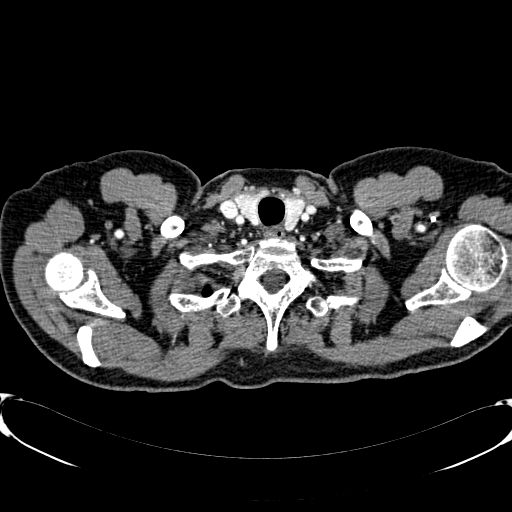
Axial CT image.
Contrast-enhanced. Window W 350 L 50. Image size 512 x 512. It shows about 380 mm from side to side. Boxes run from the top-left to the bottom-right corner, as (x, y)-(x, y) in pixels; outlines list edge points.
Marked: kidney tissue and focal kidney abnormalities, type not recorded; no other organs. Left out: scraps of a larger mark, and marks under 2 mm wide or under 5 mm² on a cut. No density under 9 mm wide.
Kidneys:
No kidney is on this slice, which lies about 30 cm above the level of the kidneys.